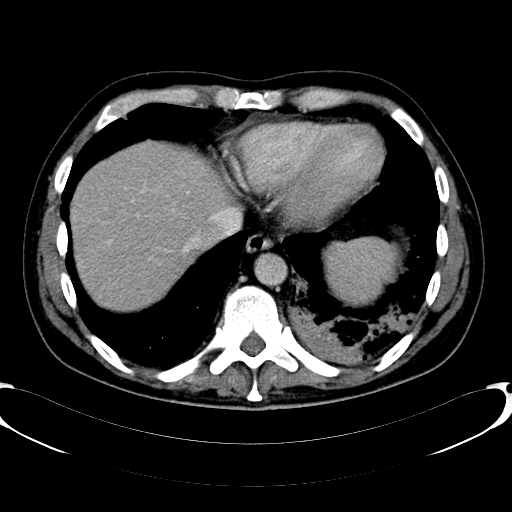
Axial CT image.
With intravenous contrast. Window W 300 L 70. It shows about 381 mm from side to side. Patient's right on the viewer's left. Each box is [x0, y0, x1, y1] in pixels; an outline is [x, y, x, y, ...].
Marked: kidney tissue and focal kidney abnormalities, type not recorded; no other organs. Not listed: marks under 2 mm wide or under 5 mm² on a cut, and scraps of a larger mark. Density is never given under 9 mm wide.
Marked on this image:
This slice is roughly 4 cm above the level of the kidneys and shows no kidney.